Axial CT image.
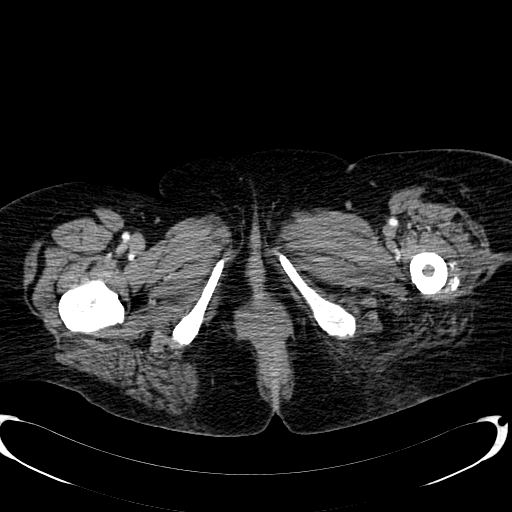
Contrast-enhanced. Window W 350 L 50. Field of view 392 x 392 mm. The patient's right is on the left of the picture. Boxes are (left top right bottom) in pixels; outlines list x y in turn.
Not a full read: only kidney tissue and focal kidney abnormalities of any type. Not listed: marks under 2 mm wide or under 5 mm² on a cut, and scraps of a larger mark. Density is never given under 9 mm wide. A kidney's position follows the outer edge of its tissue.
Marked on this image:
This slice is about 24 cm below the level of the kidneys and shows no kidney.